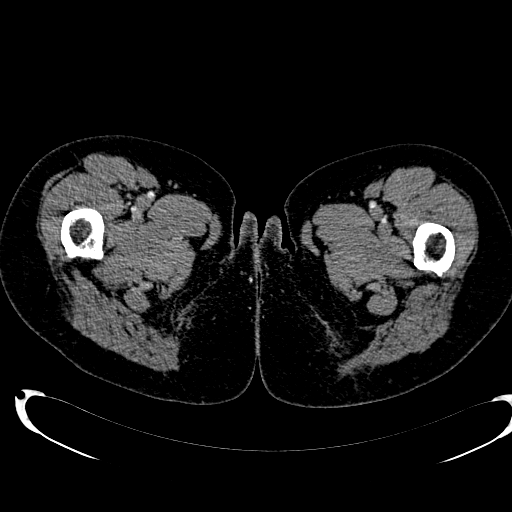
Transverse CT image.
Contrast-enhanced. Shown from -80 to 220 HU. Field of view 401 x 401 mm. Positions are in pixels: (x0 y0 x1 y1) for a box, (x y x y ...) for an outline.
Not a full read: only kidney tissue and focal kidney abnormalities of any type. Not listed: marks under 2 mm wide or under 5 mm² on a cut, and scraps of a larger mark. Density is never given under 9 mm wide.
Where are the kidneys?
This slice is roughly 22 cm below the level of the kidneys and shows no kidney.
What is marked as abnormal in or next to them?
None.